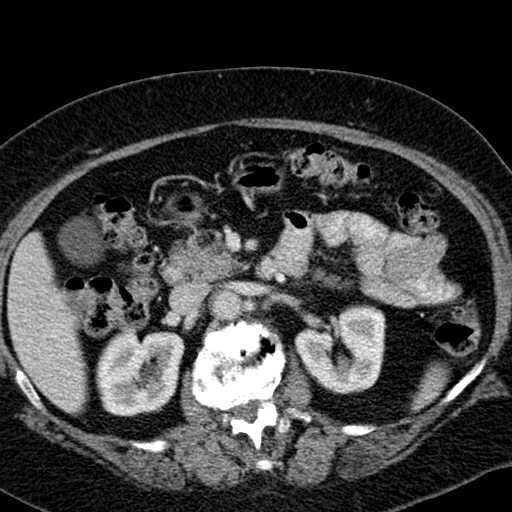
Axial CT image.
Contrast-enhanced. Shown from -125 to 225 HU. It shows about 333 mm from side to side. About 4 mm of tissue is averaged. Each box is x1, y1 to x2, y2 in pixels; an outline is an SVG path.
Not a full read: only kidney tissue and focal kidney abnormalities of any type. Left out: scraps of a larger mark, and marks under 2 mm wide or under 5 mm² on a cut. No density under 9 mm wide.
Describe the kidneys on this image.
Right kidney tissue: x1=95 y1=327 x2=185 y2=418. The left renal parenchyma is at x1=293 y1=304 x2=386 y2=394.
No focal lesion is recorded in either kidney on this cut.